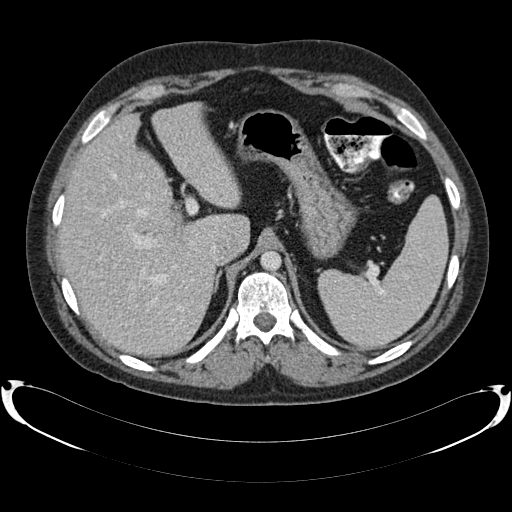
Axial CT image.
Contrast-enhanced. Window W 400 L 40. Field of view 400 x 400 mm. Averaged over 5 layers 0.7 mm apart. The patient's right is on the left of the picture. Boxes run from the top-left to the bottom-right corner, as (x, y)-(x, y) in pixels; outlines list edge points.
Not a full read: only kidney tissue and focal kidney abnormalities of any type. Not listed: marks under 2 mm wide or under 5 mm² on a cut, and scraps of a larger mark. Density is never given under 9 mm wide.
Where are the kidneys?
No kidney is on this slice, which lies about 3 cm above the level of the kidneys.
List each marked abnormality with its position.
None.